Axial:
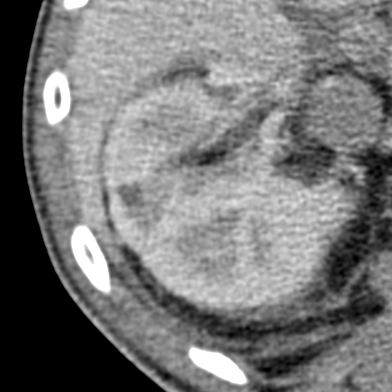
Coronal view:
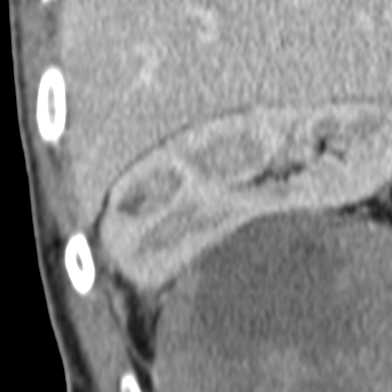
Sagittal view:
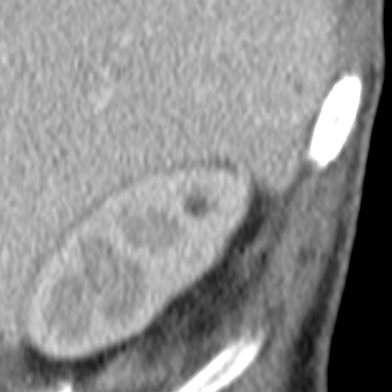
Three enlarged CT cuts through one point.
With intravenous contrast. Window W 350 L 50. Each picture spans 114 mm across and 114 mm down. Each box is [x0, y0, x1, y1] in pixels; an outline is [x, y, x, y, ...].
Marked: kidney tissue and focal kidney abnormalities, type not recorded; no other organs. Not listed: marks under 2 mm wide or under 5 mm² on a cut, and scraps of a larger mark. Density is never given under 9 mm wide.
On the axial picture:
Right kidney [100, 76, 353, 319].
Focal lesion of the right kidney, lateral part, 8 x 7 mm, at [115, 182, 144, 208].
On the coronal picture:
The right renal parenchyma is at [98, 93, 391, 292].
Focal lesion of the right kidney, lateral part, 8 x 6 mm, outline [135, 188, 139, 188, 144, 192, 146, 196, 146, 200, 134, 215, 128, 216, 119, 209, 118, 204].
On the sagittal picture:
Right kidney [18, 165, 248, 362].
8 x 7 mm focal lesion of the right kidney, at [182, 189, 209, 219].
The focal lesion at [115, 182, 144, 208] (axial), [116, 186, 148, 218] (coronal) and [182, 189, 209, 219] (sagittal) is one and the same: right kidney, 8 mm wide, 7 mm deep and 8 mm tall on these cuts.